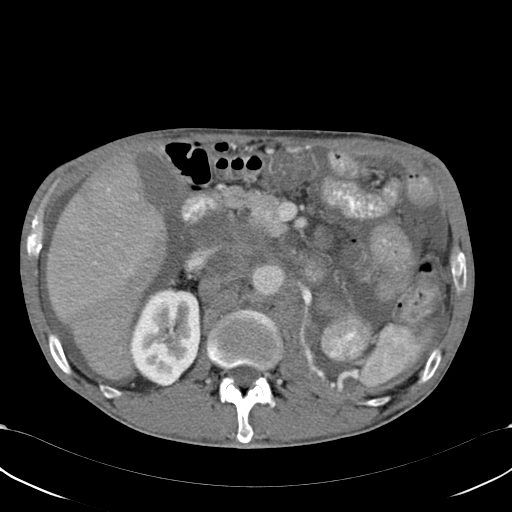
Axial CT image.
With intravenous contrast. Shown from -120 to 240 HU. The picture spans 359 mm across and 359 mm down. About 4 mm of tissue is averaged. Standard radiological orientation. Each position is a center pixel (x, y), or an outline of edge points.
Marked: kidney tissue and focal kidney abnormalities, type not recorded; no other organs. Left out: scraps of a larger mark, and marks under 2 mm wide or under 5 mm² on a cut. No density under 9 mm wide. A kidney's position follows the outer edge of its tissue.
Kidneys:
Right kidney tissue: outline (164, 291) (187, 292) (188, 294) (194, 295) (197, 299) (198, 311) (200, 312) (200, 344) (198, 345) (197, 355) (195, 356) (194, 361) (191, 363) (190, 367) (185, 369) (181, 373) (180, 377) (167, 385) (159, 384) (156, 381) (153, 381) (152, 379) (145, 377) (135, 364) (133, 356) (131, 355) (131, 339) (133, 338) (134, 329) (137, 326) (138, 319) (140, 318) (141, 312) (143, 311) (145, 304) (147, 303) (148, 299) (153, 295) (157, 294) (158, 292); the slice crosses its upper pole. The left kidney is absent.
No focal lesion is recorded in the right kidney on this cut.